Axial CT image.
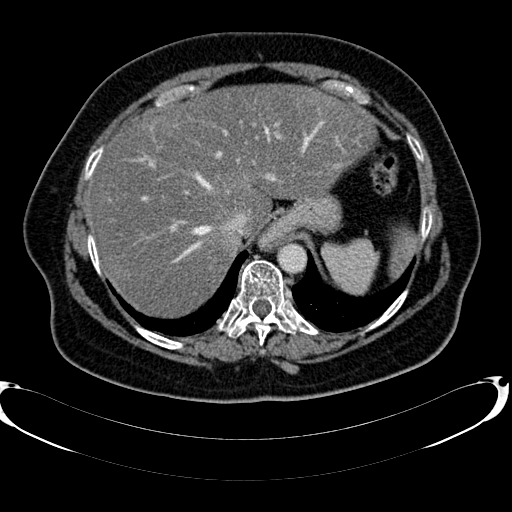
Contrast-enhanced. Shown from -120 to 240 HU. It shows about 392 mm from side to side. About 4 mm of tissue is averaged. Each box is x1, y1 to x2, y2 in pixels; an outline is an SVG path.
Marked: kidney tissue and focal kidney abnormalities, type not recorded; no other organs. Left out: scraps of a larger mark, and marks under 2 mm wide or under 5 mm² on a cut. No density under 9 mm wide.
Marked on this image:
The slice lies above the level of the kidneys, by about 3 cm; no kidney tissue is cut.